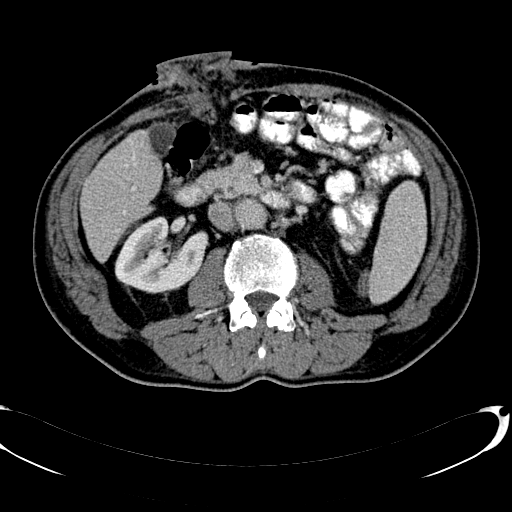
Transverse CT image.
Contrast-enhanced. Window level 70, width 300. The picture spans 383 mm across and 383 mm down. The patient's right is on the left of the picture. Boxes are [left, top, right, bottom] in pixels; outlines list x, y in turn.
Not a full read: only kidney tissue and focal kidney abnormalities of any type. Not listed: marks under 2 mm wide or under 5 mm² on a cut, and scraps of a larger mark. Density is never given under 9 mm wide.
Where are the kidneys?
Right kidney tissue: [113, 216, 209, 295], at the level of its interpolar region. This cut lies at the very end of the left kidney.
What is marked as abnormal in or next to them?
The right kidney shows no marked abnormality here.